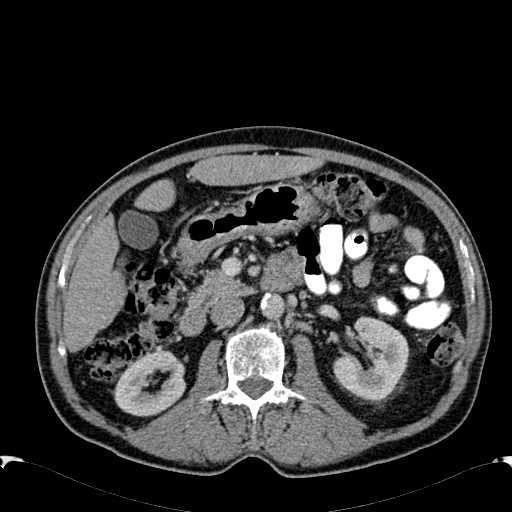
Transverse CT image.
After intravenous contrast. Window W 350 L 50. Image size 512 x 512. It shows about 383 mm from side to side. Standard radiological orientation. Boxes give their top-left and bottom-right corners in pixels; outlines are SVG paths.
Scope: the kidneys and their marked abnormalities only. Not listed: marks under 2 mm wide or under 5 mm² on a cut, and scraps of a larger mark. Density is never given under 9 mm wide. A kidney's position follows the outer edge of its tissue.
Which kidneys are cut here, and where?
Right kidney tissue: x1=113 y1=350 x2=188 y2=418. Left kidney tissue: x1=331 y1=315 x2=411 y2=402, at the level of its mid portion.
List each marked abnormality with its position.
No focal abnormality is recorded in either kidney on this cut.